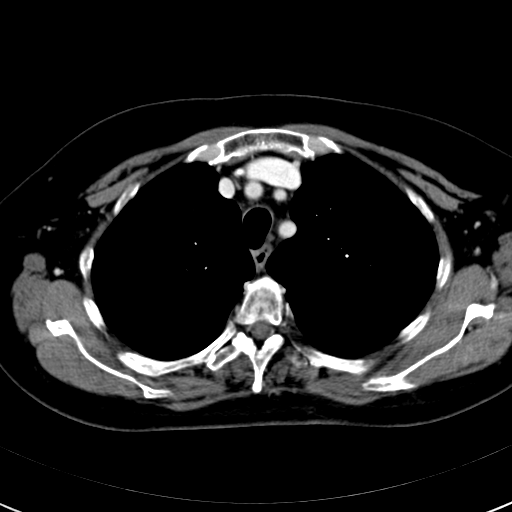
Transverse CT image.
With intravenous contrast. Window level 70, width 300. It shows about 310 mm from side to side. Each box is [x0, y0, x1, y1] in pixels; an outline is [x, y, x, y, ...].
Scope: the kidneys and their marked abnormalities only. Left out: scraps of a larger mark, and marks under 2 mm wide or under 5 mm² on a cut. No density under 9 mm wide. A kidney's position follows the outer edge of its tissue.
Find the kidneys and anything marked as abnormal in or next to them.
The slice lies above the level of the kidneys, by about 19 cm; no kidney tissue is cut.